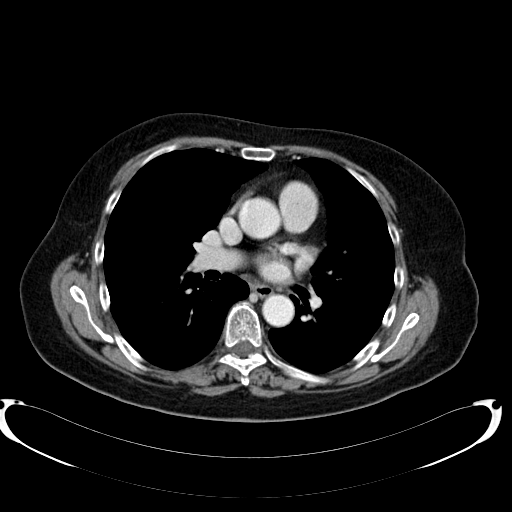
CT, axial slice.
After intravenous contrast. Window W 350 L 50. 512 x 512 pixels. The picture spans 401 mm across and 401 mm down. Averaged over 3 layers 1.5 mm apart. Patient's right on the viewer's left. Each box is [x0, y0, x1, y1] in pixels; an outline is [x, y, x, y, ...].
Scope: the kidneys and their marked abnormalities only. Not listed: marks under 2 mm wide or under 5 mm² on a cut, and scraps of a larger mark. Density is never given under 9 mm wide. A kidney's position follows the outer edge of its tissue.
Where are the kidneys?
This slice is roughly 12 cm above the level of the kidneys and shows no kidney.
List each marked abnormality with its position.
None.